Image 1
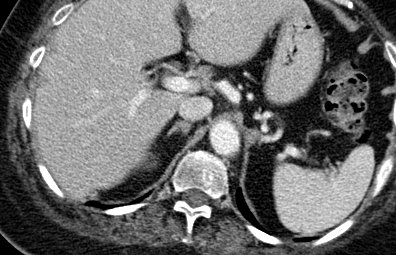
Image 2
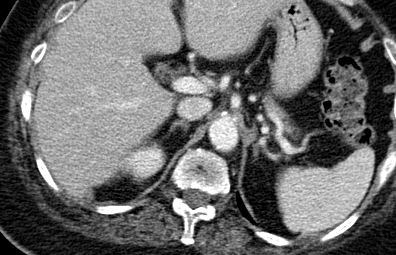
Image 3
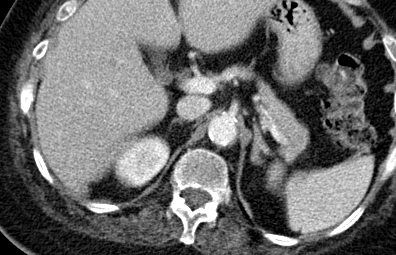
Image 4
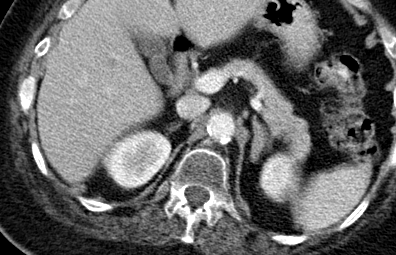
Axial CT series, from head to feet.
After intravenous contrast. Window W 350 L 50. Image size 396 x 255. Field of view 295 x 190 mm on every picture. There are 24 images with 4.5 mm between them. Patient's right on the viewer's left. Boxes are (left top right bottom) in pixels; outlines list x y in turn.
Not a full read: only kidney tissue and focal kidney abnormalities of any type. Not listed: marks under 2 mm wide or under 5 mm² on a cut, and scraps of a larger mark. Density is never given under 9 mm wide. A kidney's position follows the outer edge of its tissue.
The right kidney comes into view on image 2. Left kidney: first seen on image 3. Image 3: right kidney (116 137 171 187) and left kidney (267 161 283 188). Images 1 to 4: no abnormality recorded.
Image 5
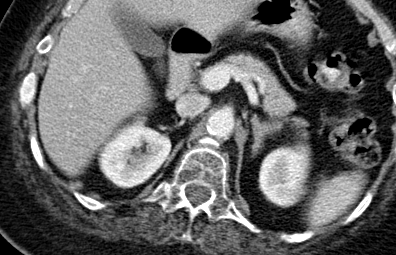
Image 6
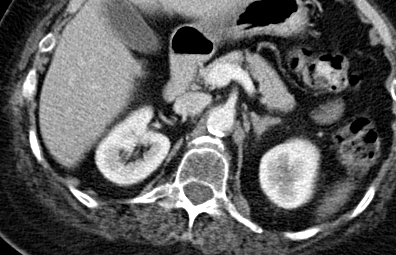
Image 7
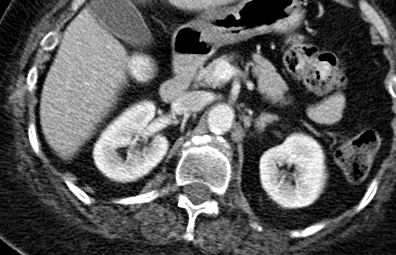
On image 7, right kidney (92 101 170 184) and left kidney (257 133 327 210). Images 5 to 7: no abnormality recorded.
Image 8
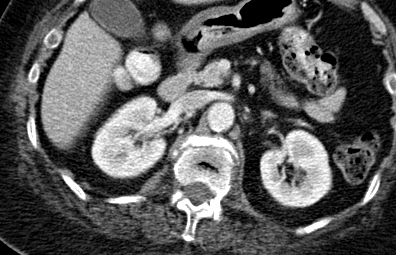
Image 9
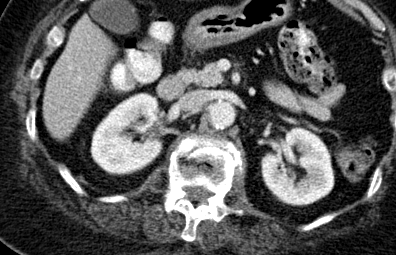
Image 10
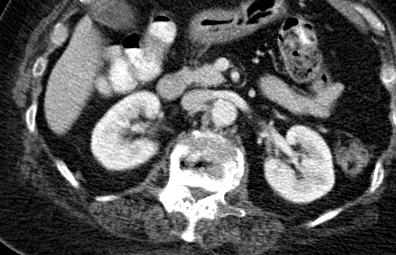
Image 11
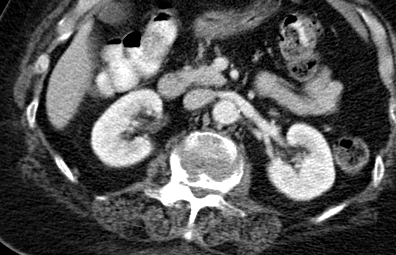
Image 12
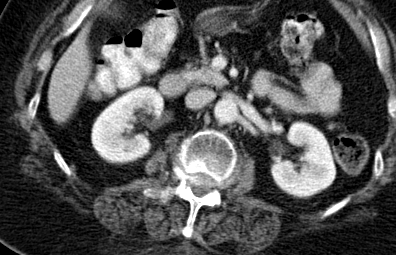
On image 8, right kidney (90 96 167 180) and left kidney (258 129 333 208). Images 8 to 12: no abnormality recorded.
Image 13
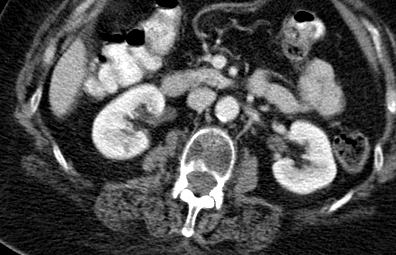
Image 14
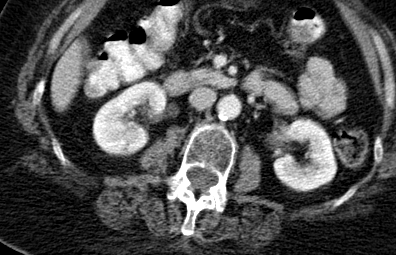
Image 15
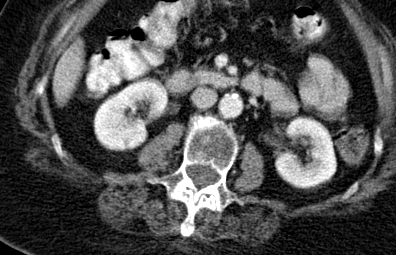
Image 13: right kidney (90 83 166 163) and left kidney (271 120 339 196). No abnormality is marked on images 13 to 15.
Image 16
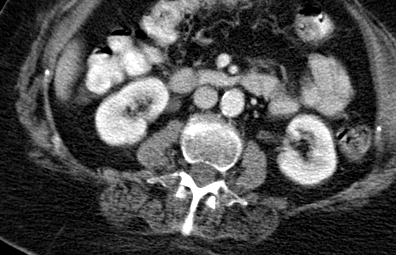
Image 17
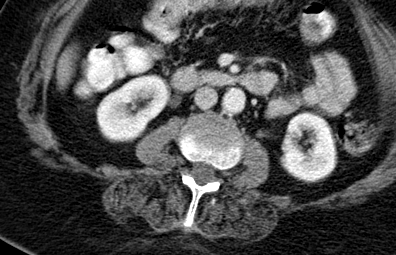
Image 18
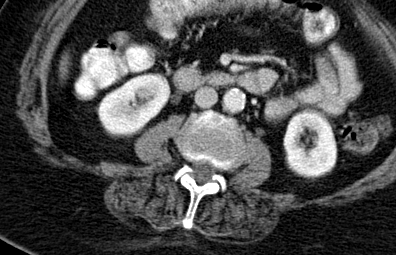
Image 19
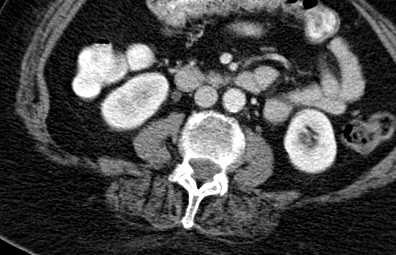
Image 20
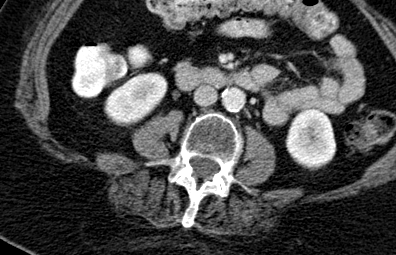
On image 16, right kidney (93 77 170 148) and left kidney (276 114 339 187). Images 16 to 20: no abnormality recorded.
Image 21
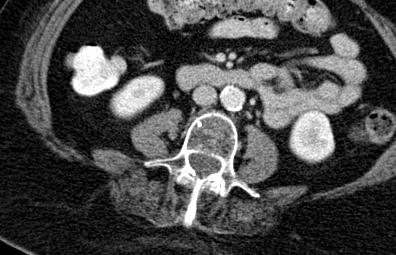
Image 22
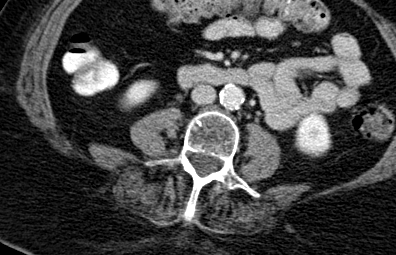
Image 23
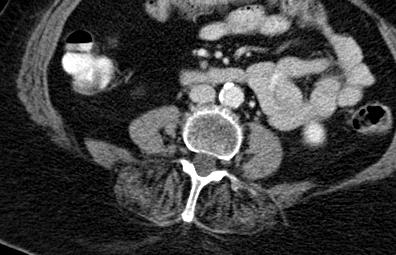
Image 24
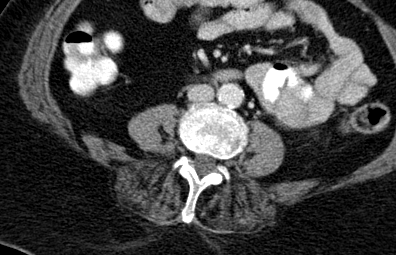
On image 23, left kidney (303 120 326 147). No abnormality is marked on images 21 to 24. The right kidney ends on image 22. Left kidney: last seen on image 23.
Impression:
The right kidney measures about 11.5 cm from pole to pole (tissue volume about 140 mL), with no marked abnormalities.
The left kidney measures about 11 cm from pole to pole (tissue volume about 120 mL), with no marked abnormalities.